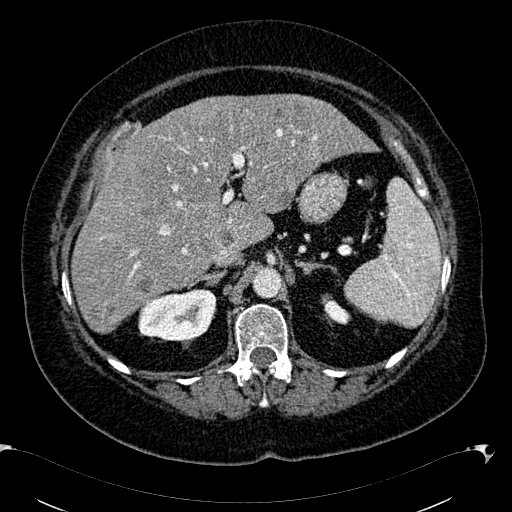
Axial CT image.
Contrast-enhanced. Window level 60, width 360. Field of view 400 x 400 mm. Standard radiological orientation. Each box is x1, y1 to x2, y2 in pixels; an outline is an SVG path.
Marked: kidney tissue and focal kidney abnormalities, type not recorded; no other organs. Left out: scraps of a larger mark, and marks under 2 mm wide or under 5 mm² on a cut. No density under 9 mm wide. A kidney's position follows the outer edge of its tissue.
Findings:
Right kidney tissue: x1=139 y1=288 x2=218 y2=343, cut through its upper third. Left kidney x1=322 y1=296 x2=349 y2=325, cut through its upper third.
No abnormality is recorded in either kidney on this cut.